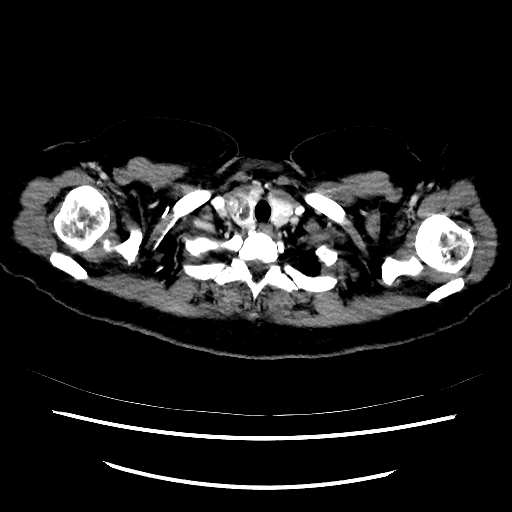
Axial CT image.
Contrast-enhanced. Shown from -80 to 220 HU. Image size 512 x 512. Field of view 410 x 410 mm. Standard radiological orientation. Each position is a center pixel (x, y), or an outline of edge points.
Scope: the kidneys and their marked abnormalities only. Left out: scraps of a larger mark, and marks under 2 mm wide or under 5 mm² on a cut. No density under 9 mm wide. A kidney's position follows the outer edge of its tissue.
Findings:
No kidney is on this slice, which lies roughly 24 cm above the level of the kidneys.